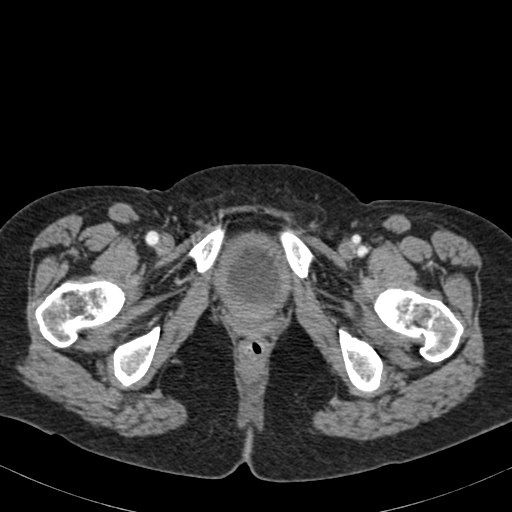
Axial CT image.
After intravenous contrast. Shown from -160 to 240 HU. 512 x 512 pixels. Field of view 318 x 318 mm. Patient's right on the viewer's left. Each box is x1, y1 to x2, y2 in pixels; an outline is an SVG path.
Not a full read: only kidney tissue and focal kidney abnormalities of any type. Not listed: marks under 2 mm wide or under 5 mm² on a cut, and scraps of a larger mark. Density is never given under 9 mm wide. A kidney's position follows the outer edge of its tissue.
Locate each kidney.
No kidney is on this slice, which lies roughly 21 cm below the level of the kidneys.
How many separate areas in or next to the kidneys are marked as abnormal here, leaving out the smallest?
None.